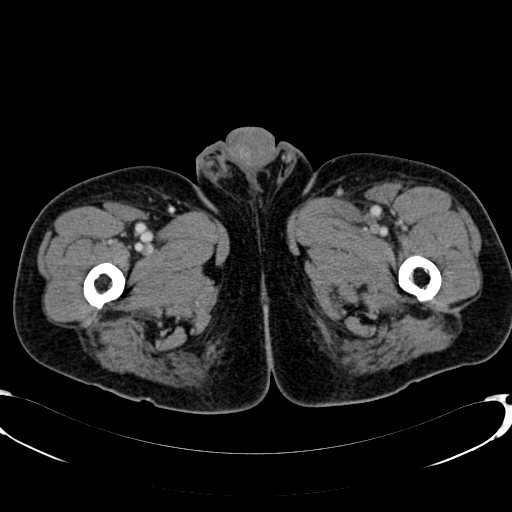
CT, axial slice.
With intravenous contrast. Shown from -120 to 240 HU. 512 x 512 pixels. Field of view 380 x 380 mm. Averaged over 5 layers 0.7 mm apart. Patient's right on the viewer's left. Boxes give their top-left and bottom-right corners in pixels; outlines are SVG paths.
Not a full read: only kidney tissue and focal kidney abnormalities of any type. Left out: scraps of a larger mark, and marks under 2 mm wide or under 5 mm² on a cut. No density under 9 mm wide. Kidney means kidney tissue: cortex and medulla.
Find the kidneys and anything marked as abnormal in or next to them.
This slice is about 26 cm below the level of the kidneys and shows no kidney.